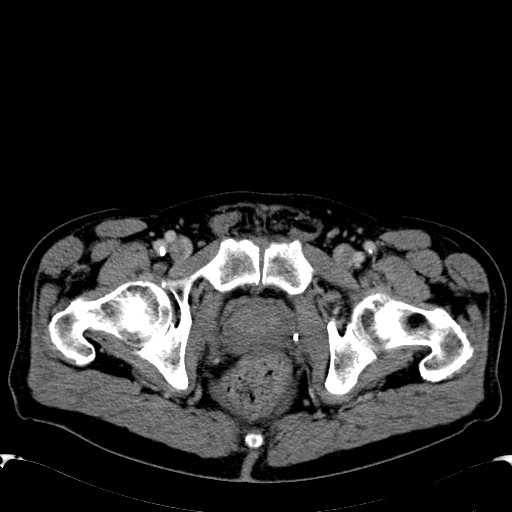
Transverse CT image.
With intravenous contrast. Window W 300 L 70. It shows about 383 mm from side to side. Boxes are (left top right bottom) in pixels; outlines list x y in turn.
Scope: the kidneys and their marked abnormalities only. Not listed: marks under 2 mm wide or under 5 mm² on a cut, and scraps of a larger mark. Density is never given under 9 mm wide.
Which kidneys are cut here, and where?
No kidney is on this slice, which lies roughly 19 cm below the level of the kidneys.
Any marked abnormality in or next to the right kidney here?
No.
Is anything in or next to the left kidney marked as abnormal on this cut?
No.